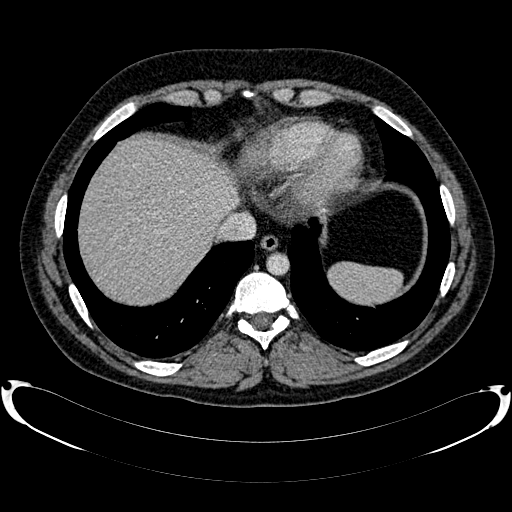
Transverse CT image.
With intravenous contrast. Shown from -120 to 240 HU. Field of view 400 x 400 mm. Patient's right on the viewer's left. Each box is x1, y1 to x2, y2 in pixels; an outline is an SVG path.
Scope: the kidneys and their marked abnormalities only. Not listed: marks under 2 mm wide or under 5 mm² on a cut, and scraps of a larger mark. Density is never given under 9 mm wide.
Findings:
The slice lies above the level of the kidneys, by roughly 8 cm; no kidney tissue is cut.